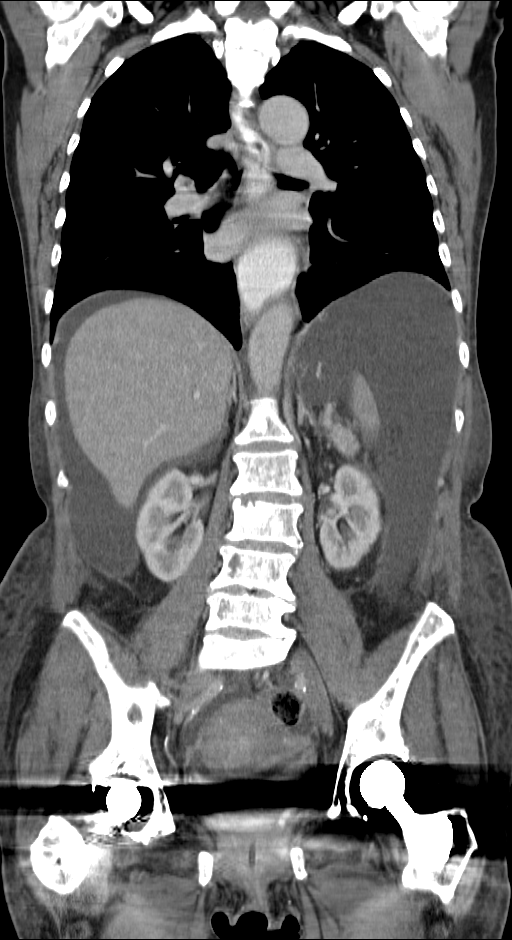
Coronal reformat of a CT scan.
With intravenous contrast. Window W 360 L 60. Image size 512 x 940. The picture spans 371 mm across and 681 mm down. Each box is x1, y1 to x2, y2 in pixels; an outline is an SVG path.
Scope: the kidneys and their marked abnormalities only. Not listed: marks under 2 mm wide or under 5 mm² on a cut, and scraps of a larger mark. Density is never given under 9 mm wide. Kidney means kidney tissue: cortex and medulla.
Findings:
The right renal parenchyma is at x1=134 y1=467 x2=205 y2=586. Left kidney x1=318 y1=464 x2=382 y2=573.
No abnormality is recorded in either kidney on this cut.